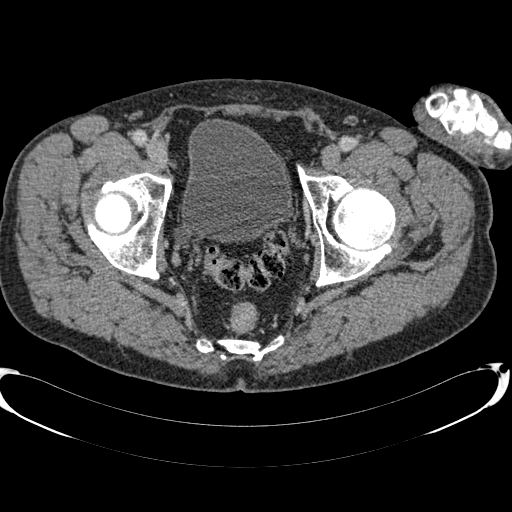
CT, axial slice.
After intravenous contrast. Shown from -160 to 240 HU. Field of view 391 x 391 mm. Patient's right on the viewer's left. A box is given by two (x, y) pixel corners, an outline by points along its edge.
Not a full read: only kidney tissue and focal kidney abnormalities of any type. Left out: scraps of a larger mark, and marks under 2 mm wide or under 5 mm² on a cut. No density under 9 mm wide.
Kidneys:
No kidney is on this slice, which lies about 15 cm below the level of the kidneys.